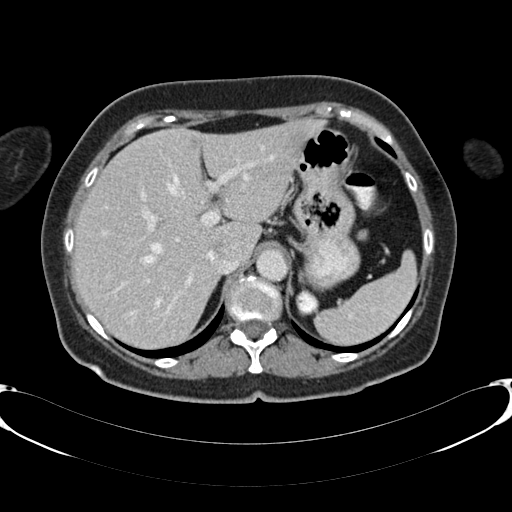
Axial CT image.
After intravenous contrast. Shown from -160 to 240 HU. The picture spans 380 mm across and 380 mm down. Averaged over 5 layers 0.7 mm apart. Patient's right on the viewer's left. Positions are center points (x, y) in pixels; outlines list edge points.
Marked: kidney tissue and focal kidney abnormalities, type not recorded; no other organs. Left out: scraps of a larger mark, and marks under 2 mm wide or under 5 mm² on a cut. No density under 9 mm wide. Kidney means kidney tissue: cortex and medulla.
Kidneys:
The slice lies above the level of the kidney, by roughly 3 cm; no kidney tissue is cut.